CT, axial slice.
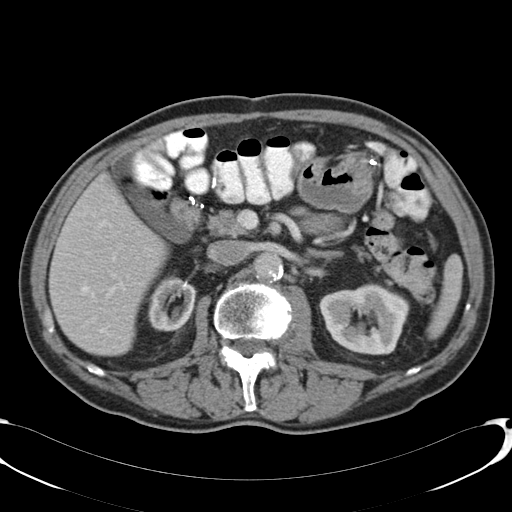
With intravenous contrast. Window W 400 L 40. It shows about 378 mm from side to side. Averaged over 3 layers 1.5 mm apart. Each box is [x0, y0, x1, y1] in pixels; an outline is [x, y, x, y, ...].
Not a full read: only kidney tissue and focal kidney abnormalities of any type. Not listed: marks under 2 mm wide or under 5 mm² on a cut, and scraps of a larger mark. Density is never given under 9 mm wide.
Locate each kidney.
Right kidney tissue: outline [168, 279, 180, 280, 183, 283, 187, 283, 189, 286, 195, 289, 196, 297, 194, 309, 192, 310, 191, 317, 188, 319, 186, 324, 182, 328, 177, 330, 161, 331, 154, 328, 152, 325, 149, 318, 149, 312, 150, 306, 152, 305, 154, 291, 164, 280], at the level of its upper pole. Left kidney tissue: outline [367, 284, 377, 284, 378, 286, 381, 286, 384, 289, 389, 290, 391, 293, 400, 295, 408, 302, 408, 316, 406, 317, 405, 324, 402, 327, 400, 339, 398, 340, 394, 351, 390, 354, 372, 355, 363, 354, 362, 352, 351, 351, 350, 349, 345, 348, 337, 343, 330, 335, 328, 329, 326, 328, 324, 315, 322, 314, 320, 307, 321, 299, 325, 295, 335, 293, 336, 291, 354, 291, 357, 290, 359, 287, 366, 286].
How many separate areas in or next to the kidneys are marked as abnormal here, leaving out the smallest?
None.
No focal abnormality is marked in either kidney on this image.